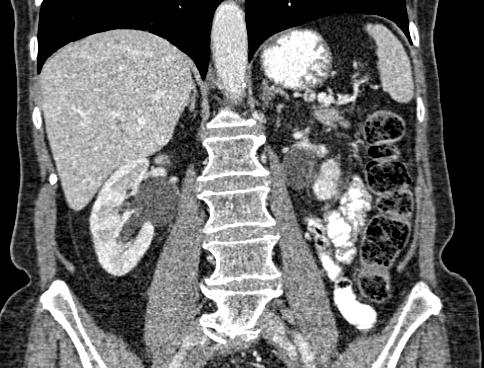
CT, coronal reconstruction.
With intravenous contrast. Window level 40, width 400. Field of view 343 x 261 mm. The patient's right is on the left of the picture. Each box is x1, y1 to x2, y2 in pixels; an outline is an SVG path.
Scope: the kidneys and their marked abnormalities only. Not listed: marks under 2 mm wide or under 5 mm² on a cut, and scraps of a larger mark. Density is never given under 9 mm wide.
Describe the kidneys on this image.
The right renal parenchyma is at x1=87 y1=156 x2=156 y2=278. Left kidney x1=311 y1=157 x2=343 y2=202.
No abnormality is recorded in either kidney on this cut.